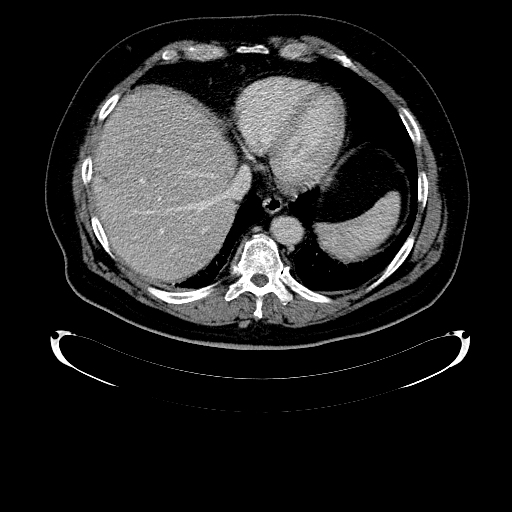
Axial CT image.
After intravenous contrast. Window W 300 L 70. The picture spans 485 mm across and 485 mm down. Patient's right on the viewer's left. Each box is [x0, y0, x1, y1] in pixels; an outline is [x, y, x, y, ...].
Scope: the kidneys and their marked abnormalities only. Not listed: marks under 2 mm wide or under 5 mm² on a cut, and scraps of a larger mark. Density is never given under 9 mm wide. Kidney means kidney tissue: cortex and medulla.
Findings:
No kidney is on this slice, which lies roughly 6 cm above the level of the kidneys.